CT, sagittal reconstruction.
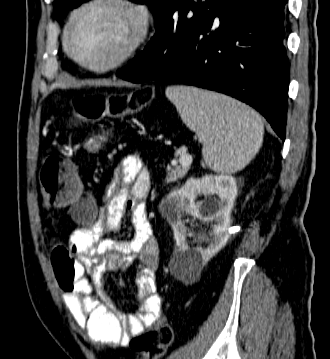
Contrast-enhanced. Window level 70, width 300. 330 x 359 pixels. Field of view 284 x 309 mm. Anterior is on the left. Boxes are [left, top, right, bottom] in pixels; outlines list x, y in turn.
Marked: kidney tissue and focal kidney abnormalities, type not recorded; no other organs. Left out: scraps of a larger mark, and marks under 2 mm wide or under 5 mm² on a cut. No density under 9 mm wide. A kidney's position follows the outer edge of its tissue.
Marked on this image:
Left kidney tissue: outline [214, 174, 221, 174, 223, 176, 236, 176, 237, 199, 232, 215, 233, 235, 229, 242, 213, 257, 210, 263, 204, 269, 204, 272, 201, 273, 202, 267, 204, 265, 204, 261, 202, 256, 197, 251, 193, 249, 189, 249, 187, 251, 178, 251, 175, 254, 172, 254, 173, 249, 178, 249, 179, 247, 175, 245, 174, 236, 166, 221, 172, 224, 174, 224, 178, 220, 179, 210, 172, 199, 164, 198, 169, 190, 173, 190, 175, 188, 182, 188, 186, 184, 188, 179, 193, 176, 198, 178, 203, 178, 205, 176, 212, 176].
Lesion of the left kidney, anterior part, 24 by 17 mm, at [158, 197, 180, 226]; about 20 HU inside, darker than the nearby kidney tissue (about 70 HU).
Lesion of the left kidney, anterior lower pole, 32 by 30 mm, at [168, 248, 205, 287]; about 20 HU inside, darker than the nearby kidney tissue (about 80 HU).
Lesion of the left kidney, at [173, 245, 180, 250]; smaller than 5 mm in this plane.
Lesion of the left kidney, 20 by 16 mm, at [198, 197, 220, 219]; attenuation near 10 HU, darker than the nearby kidney tissue (about 80 HU).